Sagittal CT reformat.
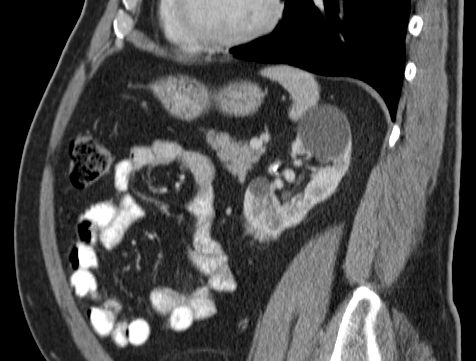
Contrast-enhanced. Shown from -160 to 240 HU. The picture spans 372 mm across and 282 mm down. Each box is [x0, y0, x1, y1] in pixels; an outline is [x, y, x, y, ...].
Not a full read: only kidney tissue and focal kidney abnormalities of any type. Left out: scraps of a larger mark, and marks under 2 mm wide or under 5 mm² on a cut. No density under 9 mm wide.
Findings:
Left kidney tissue: in two parts, outline [350, 146, 351, 152, 349, 166, 347, 172, 339, 182, 337, 188, 325, 200, 313, 207, 301, 222, 296, 226, 285, 230, 276, 238, 268, 236, 262, 241, 258, 241, 248, 232, 247, 223, 243, 211, 246, 191, 256, 198, 269, 198, 273, 196, 274, 203, 277, 206, 287, 206, 296, 199, 303, 198, 305, 196, 306, 188, 316, 169, 319, 169, 326, 164, 330, 158, 340, 155] and outline [298, 137, 301, 143, 311, 155, 308, 154, 299, 155, 293, 153, 294, 141].
20 x 16 mm lesion of the left kidney, anterior part, outline [257, 177, 262, 177, 269, 182, 271, 191, 271, 197, 270, 198, 255, 198, 248, 192, 250, 182]; mean about 10 HU, lower than the kidney tissue beside it (about 80 HU). Lesion of the left kidney, at [264, 235, 273, 243]; only its edge is cut here. The left kidney has a lesion of 11 x 9 mm, lower third, at [268, 216, 284, 230]. 46 x 42 mm lesion of the left kidney, upper third, outline [320, 104, 332, 104, 337, 106, 346, 116, 350, 127, 349, 147, 341, 155, 331, 158, 326, 163, 312, 155, 301, 144, 297, 133, 299, 121, 304, 113, 313, 106]; mean about 5 HU, close to water in density. The left kidney has a lesion of 5 x 4 mm, posterior part, at [305, 197, 312, 206].